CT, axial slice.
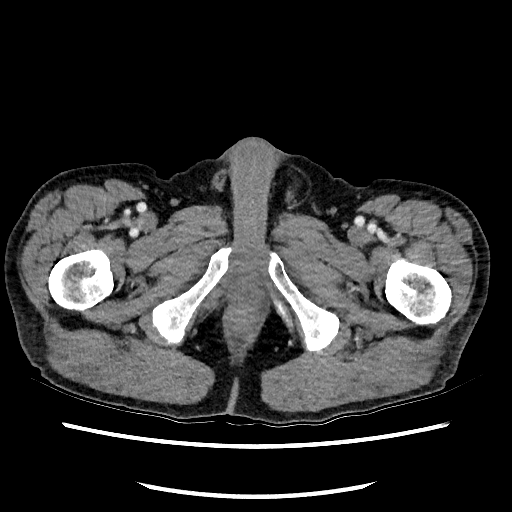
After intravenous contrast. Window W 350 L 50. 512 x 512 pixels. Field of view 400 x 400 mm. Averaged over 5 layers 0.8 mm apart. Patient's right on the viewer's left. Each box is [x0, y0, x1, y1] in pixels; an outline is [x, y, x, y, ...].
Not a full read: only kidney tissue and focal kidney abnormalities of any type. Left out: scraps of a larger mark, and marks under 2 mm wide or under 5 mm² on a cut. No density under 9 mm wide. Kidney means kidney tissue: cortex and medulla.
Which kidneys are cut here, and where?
This slice is about 24 cm below the level of the kidneys and shows no kidney.
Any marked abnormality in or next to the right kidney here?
No.
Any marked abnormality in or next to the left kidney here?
No.